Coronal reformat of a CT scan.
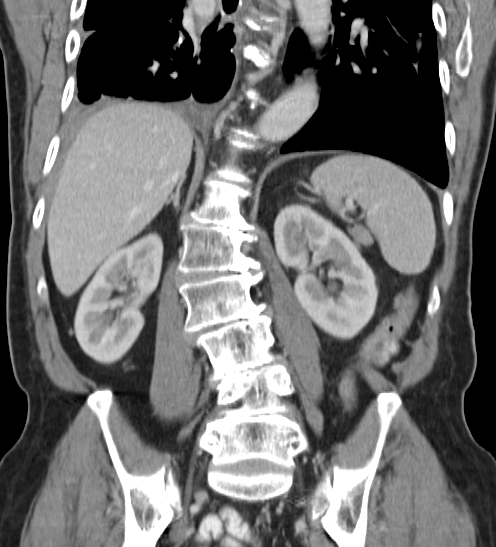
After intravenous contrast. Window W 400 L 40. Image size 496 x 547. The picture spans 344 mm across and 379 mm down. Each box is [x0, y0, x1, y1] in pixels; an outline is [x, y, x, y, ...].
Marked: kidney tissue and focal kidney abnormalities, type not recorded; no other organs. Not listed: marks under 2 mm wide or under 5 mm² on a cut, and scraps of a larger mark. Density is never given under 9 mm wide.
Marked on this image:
Right kidney [72, 234, 165, 365]. Left kidney tissue: [272, 204, 379, 340].
No focal lesion is recorded in either kidney on this cut.